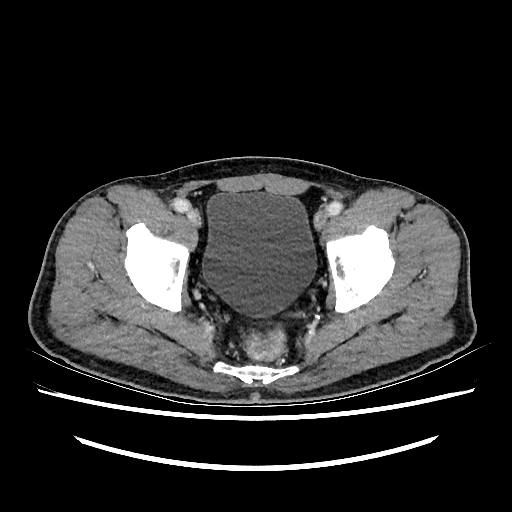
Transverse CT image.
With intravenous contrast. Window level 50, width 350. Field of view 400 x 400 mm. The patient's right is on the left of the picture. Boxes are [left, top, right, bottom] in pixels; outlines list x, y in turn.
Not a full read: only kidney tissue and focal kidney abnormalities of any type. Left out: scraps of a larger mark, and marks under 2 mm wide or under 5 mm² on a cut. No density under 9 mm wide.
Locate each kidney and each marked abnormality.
The slice lies below the level of the kidneys, by about 14 cm; no kidney tissue is cut.